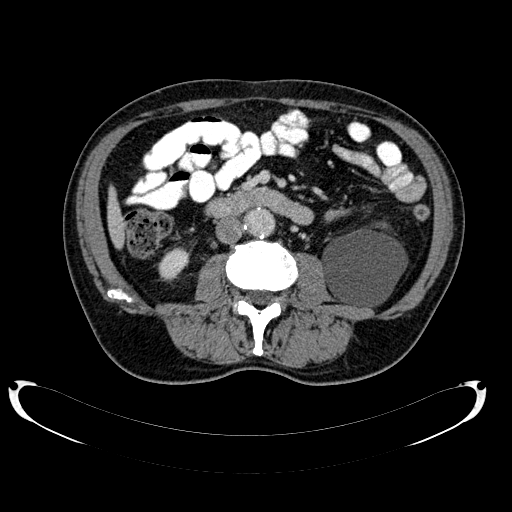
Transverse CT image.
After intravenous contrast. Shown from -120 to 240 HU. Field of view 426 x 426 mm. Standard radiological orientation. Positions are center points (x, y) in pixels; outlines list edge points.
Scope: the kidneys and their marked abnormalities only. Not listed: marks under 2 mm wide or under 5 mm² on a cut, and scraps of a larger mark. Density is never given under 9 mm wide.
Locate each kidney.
Right kidney tissue: outline (179, 249) (184, 249) (186, 251) (188, 254) (188, 261) (183, 270) (175, 278) (168, 278) (167, 279) (161, 276) (161, 266) (164, 258) (170, 251), at the level of its lower third. No left kidney tissue is outlined on this cut, only the focal abnormality.
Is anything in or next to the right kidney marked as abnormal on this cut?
No. No focal abnormality is recorded in the right kidney on this cut.
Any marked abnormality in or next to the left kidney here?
Yes. Focal abnormality of the left kidney, 74 x 66 mm, outline (359, 229) (372, 229) (398, 239) (409, 255) (407, 268) (402, 274) (400, 280) (395, 285) (395, 289) (392, 295) (386, 301) (374, 307) (351, 306) (338, 301) (334, 295) (329, 291) (329, 288) (325, 285) (323, 278) (323, 268) (321, 265) (323, 248) (328, 244) (333, 237) (343, 236); about 5 HU inside, close to water in density.